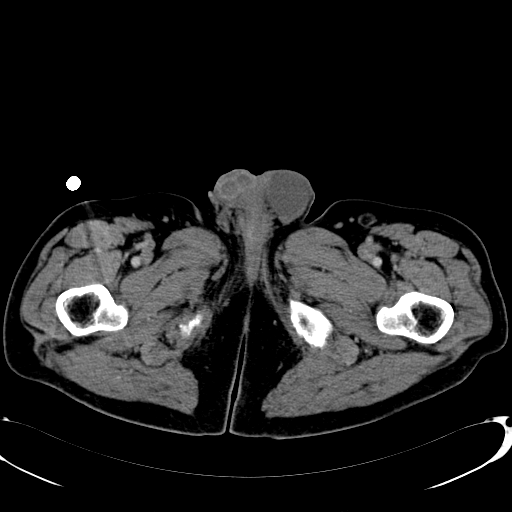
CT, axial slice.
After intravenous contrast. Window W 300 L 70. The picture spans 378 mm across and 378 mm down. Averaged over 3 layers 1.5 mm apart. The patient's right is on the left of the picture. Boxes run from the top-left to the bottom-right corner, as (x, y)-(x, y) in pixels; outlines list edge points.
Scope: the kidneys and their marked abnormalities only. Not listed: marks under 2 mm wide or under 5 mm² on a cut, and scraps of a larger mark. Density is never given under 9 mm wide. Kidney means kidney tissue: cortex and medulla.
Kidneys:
This slice is roughly 21 cm below the level of the kidneys and shows no kidney.